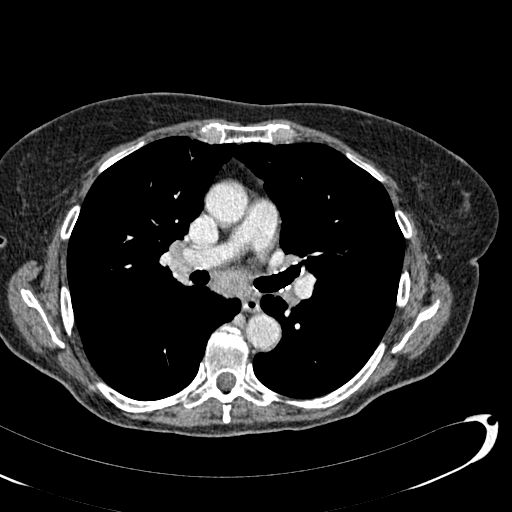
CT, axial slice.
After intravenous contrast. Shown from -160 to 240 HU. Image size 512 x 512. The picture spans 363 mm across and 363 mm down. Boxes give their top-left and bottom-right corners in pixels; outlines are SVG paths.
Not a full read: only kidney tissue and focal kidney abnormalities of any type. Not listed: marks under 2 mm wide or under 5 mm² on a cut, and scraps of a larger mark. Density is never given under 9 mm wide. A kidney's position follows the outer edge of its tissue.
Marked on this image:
The slice lies above the level of the kidneys, by about 15 cm; no kidney tissue is cut.